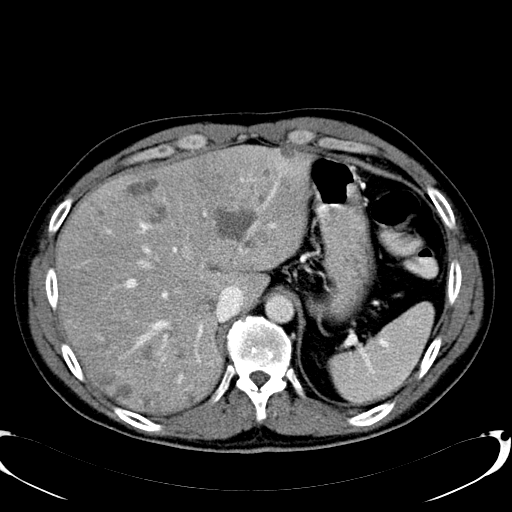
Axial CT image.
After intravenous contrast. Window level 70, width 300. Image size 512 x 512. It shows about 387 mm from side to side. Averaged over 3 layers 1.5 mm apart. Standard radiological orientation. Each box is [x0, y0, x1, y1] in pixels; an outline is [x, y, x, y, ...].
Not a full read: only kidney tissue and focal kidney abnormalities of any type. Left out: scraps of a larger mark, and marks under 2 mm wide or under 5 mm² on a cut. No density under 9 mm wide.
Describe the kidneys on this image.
This slice is less than 3 cm above the level of the kidney and shows no kidney.